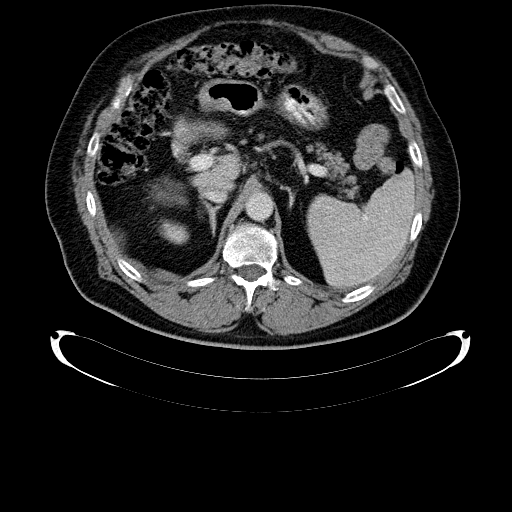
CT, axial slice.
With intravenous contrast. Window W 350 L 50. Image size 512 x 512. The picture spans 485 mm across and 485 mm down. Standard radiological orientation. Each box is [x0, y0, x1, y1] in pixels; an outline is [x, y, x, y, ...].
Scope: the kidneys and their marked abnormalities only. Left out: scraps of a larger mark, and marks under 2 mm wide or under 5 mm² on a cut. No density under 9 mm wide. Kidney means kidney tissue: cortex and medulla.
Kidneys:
The right renal parenchyma is at [160, 221, 190, 245], cut through its upper pole. The left kidney is not seen on this cut.
No focal lesion is recorded in the right kidney on this cut.